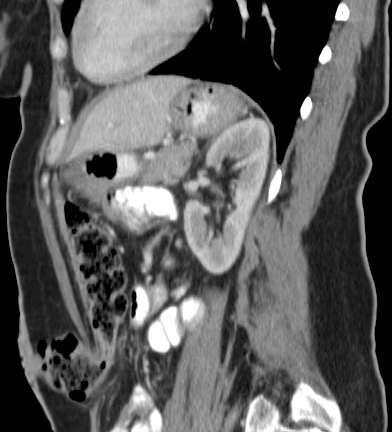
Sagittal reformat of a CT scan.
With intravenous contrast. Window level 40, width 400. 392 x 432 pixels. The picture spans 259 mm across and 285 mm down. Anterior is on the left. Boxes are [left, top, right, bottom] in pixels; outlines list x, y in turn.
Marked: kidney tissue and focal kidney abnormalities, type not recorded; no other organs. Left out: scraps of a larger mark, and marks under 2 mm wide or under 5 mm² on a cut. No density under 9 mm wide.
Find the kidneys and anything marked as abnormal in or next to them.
Left kidney tissue: outline [247, 118, 261, 118, 267, 125, 269, 130, 268, 162, 266, 174, 256, 205, 246, 226, 244, 240, 238, 257, 228, 270, 220, 275, 215, 275, 203, 266, 189, 246, 184, 229, 184, 209, 188, 201, 197, 201, 202, 205, 203, 219, 207, 228, 208, 241, 210, 245, 213, 242, 213, 239, 220, 239, 223, 237, 225, 230, 224, 224, 232, 211, 236, 208, 237, 180, 240, 175, 242, 162, 248, 156, 228, 156, 221, 161, 218, 168, 214, 168, 207, 164, 206, 155, 213, 142, 225, 130].
No abnormality is recorded in the left kidney on this cut.